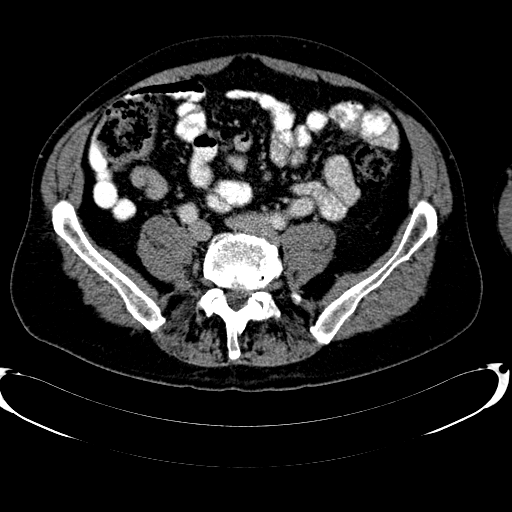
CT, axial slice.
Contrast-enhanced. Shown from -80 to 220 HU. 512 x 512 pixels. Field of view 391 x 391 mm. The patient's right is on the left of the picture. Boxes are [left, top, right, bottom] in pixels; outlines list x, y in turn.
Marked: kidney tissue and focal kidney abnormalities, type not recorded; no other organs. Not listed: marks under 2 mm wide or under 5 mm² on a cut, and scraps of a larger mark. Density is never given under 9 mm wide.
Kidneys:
The slice lies below the level of the kidneys, by about 3 cm; no kidney tissue is cut.